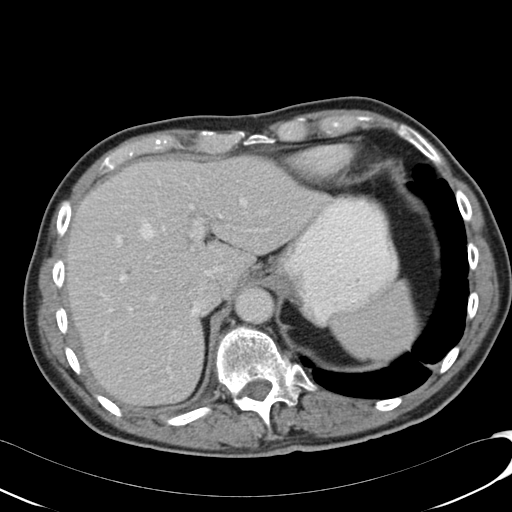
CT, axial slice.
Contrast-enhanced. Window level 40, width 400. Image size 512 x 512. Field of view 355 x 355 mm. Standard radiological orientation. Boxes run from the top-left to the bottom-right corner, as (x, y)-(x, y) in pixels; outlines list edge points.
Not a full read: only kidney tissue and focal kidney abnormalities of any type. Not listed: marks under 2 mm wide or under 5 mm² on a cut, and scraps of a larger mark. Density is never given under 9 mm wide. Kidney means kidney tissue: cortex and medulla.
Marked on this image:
This slice is less than 3 cm above the level of the kidneys and shows no kidney.